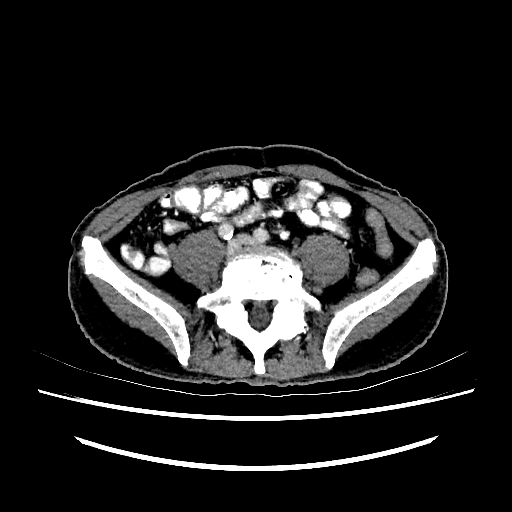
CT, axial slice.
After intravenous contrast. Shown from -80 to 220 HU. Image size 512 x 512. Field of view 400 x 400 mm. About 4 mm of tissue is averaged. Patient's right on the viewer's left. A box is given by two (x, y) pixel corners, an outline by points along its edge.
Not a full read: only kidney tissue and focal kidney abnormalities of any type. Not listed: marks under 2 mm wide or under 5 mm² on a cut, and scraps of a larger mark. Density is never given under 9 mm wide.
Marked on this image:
The slice lies below the level of the kidneys, by about 5 cm; no kidney tissue is cut.